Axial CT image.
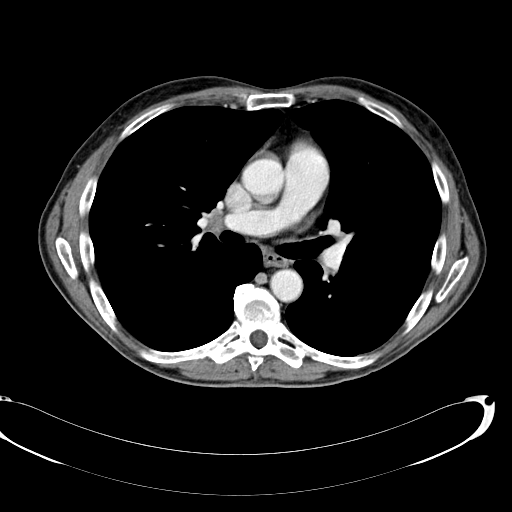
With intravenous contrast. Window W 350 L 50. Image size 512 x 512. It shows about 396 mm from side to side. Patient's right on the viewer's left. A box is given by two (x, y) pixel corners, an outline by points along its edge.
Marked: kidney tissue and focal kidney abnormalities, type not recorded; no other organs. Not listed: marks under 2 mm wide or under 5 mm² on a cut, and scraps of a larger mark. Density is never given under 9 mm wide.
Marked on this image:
This slice is roughly 13 cm above the level of the kidney and shows no kidney.